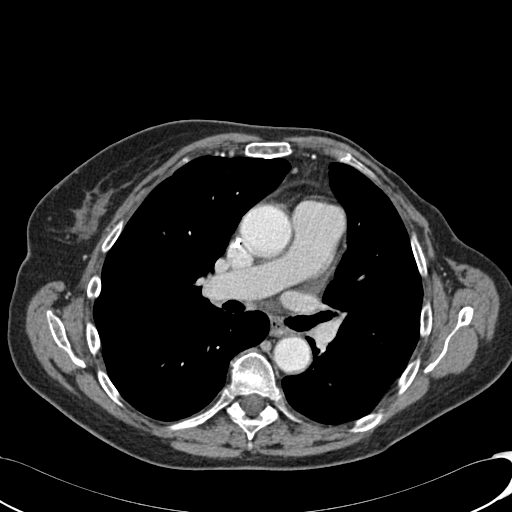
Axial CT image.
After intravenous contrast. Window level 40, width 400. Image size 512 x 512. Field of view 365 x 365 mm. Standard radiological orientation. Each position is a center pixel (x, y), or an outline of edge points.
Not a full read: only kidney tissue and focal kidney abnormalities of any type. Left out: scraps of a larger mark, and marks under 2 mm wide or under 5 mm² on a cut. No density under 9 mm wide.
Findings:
This slice is about 12 cm above the level of the kidneys and shows no kidney.